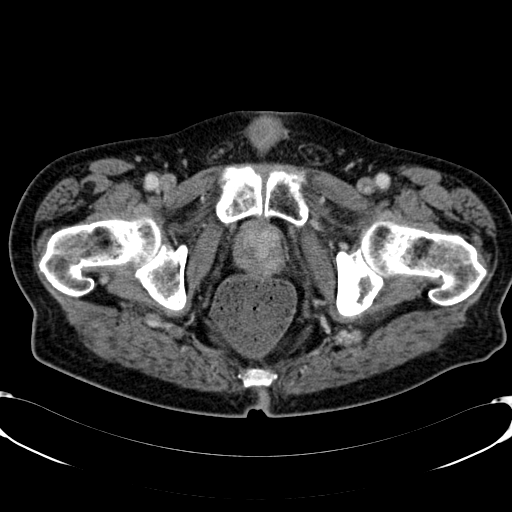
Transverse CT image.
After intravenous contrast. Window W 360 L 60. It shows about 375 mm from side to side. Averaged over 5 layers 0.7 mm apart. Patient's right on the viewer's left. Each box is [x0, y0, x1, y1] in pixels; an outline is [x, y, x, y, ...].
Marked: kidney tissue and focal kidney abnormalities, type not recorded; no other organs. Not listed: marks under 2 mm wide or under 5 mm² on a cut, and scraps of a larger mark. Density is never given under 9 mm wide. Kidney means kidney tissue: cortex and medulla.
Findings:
The slice lies below the level of the kidneys, by roughly 19 cm; no kidney tissue is cut.